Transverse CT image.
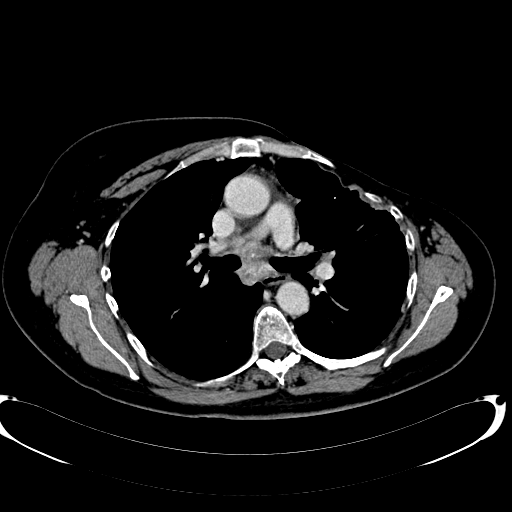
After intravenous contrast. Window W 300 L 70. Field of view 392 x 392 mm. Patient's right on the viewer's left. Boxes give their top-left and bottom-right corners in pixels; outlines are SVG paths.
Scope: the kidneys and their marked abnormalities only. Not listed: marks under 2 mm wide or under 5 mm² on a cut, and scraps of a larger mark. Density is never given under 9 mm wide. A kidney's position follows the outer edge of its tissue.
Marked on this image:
The slice lies above the level of the kidneys, by about 17 cm; no kidney tissue is cut.